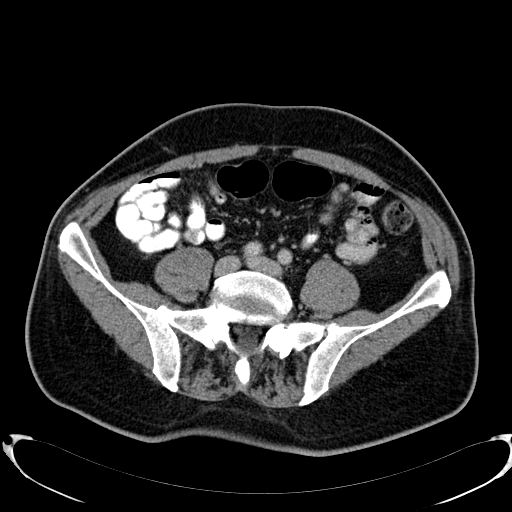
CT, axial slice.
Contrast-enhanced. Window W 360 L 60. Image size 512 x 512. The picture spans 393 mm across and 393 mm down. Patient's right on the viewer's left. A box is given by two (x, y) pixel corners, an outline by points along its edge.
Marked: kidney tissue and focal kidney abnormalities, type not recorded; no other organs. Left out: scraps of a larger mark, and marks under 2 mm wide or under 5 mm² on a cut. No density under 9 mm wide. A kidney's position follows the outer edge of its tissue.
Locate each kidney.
No kidney is on this slice, which lies about 5 cm below the level of the kidneys.
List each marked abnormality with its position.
None.